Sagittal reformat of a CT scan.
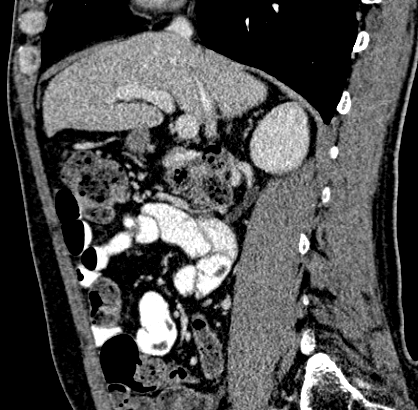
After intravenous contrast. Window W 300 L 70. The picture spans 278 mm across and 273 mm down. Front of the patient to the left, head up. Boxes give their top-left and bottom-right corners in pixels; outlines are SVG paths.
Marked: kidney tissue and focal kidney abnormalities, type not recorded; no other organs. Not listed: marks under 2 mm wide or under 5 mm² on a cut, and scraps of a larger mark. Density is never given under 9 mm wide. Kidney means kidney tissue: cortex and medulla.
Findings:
Right kidney tissue: x1=249 y1=100 x2=310 y2=174.
The right kidney shows no marked focal lesion here.